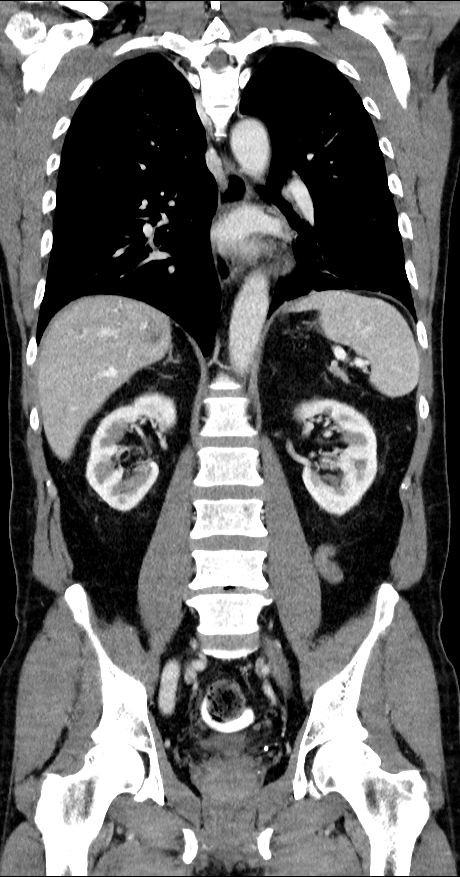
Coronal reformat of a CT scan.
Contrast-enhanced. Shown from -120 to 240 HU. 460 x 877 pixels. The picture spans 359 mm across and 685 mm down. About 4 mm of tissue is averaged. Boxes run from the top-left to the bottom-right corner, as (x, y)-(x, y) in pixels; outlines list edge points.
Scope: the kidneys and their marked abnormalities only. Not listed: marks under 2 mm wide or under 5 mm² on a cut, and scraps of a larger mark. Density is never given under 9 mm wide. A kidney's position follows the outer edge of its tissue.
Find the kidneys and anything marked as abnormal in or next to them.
Right kidney tissue: (84, 392)-(178, 514). The left renal parenchyma is at (294, 397)-(379, 517).
No focal abnormality is marked in either kidney on this image.